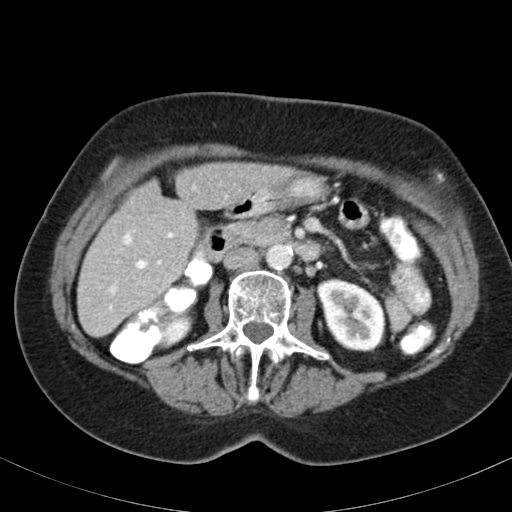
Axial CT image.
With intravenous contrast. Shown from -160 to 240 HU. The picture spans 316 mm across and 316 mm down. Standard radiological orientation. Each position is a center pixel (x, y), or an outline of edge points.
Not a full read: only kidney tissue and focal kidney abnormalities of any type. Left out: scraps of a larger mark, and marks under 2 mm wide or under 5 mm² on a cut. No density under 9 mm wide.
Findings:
Right kidney tissue: outline (180, 316) (185, 316) (186, 318) (191, 319) (190, 331) (188, 332) (188, 334) (183, 339) (179, 340) (178, 342) (174, 343) (173, 345) (165, 345) (162, 342) (162, 331) (164, 330) (165, 324) (167, 322) (171, 321) (173, 318) (179, 318), at the level of its lower pole. Left kidney tissue: outline (332, 279) (343, 280) (344, 282) (348, 282) (349, 284) (358, 285) (359, 287) (366, 290) (372, 297) (376, 298) (379, 305) (381, 306) (382, 313) (384, 314) (384, 337) (382, 338) (382, 342) (379, 344) (378, 347) (374, 348) (373, 350) (353, 350) (352, 348) (345, 347) (338, 340) (335, 339) (331, 330) (327, 326) (326, 314) (324, 313) (324, 307) (322, 306) (322, 302) (319, 298) (318, 293) (318, 287) (322, 282), cut through its lower pole.
No focal abnormality is marked in either kidney on this image.